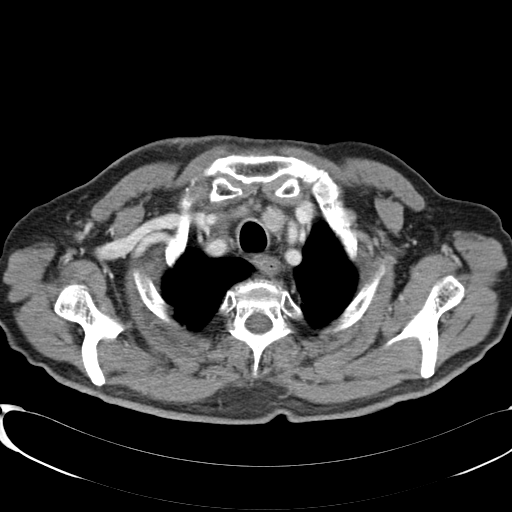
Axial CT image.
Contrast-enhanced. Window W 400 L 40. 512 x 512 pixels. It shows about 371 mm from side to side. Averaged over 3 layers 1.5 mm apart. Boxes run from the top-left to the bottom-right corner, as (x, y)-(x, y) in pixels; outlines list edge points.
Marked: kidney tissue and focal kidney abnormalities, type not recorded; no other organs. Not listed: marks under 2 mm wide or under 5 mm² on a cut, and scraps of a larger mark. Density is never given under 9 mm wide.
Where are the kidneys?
The slice lies above the level of the kidneys, by roughly 22 cm; no kidney tissue is cut.
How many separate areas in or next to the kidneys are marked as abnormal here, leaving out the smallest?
None.